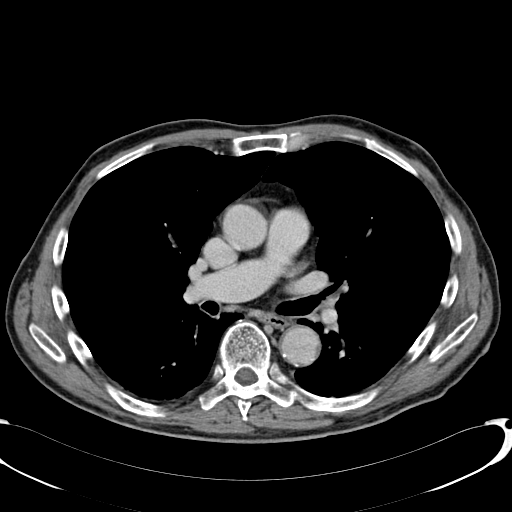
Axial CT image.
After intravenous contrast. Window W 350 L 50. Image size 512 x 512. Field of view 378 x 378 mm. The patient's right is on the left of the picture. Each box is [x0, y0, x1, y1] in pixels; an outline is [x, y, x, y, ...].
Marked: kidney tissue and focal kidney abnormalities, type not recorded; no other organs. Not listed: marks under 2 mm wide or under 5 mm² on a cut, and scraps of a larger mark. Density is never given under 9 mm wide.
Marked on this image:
This slice is roughly 16 cm above the level of the kidneys and shows no kidney.